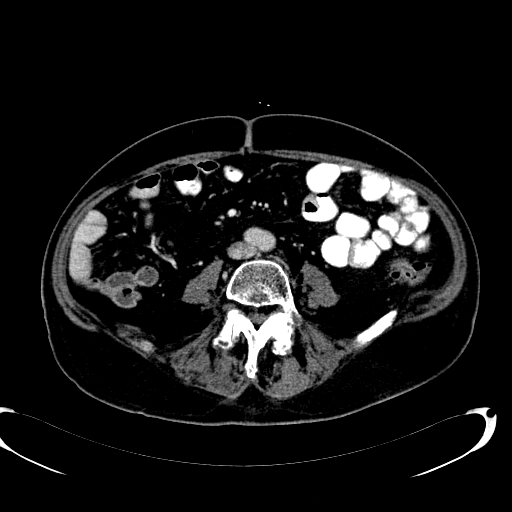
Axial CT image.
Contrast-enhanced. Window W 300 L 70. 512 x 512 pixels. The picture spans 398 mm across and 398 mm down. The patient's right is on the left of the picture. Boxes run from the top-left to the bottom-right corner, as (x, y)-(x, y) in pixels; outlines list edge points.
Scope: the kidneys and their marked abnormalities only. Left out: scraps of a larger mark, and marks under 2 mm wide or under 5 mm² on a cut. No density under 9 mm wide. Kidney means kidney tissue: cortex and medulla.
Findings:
This slice is roughly 3 cm below the level of the kidneys and shows no kidney.